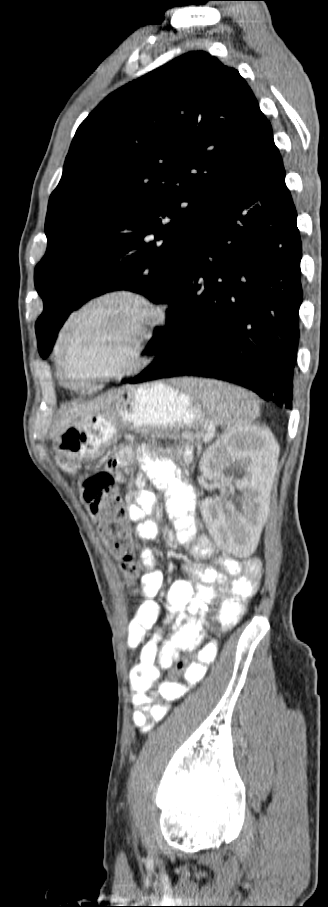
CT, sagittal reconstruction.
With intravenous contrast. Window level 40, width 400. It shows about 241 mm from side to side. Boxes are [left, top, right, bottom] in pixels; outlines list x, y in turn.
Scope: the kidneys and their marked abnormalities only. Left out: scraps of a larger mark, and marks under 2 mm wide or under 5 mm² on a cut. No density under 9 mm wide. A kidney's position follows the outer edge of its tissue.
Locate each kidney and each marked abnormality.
Left kidney tissue: outline [245, 423, 259, 423, 267, 427, 273, 433, 279, 445, 279, 458, 278, 470, 272, 493, 270, 507, 256, 551, 254, 554, 246, 558, 240, 558, 232, 554, 226, 554, 220, 549, 213, 539, 201, 513, 201, 502, 205, 500, 211, 500, 222, 493, 216, 490, 216, 487, 207, 478, 202, 475, 202, 472, 200, 470, 200, 460, 207, 449, 221, 435, 232, 427, 236, 425, 243, 425].
The left kidney shows no marked focal lesion here.